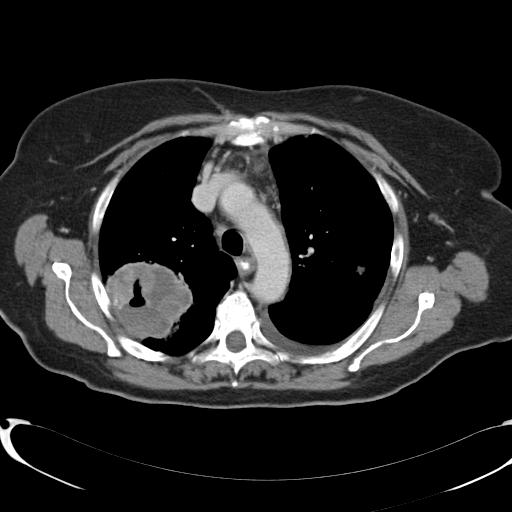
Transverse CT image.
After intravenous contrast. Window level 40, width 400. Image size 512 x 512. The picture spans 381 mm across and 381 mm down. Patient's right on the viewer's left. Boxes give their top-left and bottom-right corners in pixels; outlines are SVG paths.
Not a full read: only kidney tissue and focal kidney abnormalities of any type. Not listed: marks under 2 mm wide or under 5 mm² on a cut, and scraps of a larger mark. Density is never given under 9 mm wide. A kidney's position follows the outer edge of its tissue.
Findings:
The slice lies above the level of the kidneys, by about 18 cm; no kidney tissue is cut.